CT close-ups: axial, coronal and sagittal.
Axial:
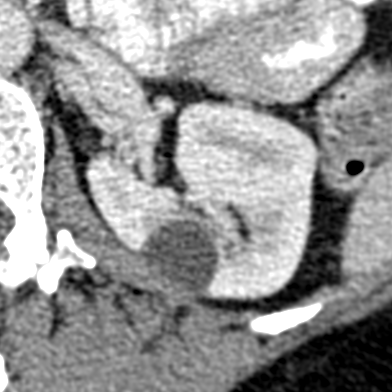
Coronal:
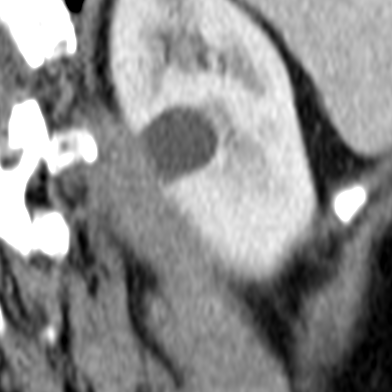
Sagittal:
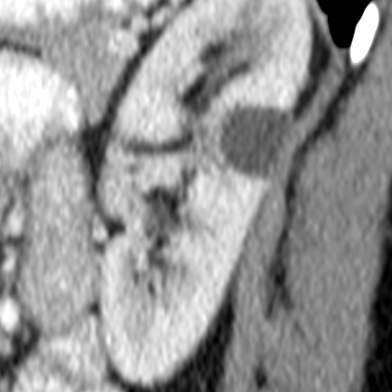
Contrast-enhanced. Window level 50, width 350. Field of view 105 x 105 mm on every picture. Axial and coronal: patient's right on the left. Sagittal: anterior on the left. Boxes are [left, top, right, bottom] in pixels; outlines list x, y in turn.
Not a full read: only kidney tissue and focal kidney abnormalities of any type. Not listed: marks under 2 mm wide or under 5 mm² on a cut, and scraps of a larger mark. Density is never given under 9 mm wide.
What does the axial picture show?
Left kidney tissue: in two parts, outline [103, 154, 122, 162, 135, 175, 142, 180, 147, 180, 158, 190, 169, 191, 174, 204, 185, 213, 185, 219, 168, 221, 149, 232, 138, 251, 126, 244, 102, 217, 92, 195, 89, 167] and outline [209, 101, 217, 106, 249, 108, 255, 113, 261, 113, 281, 121, 298, 131, 315, 150, 317, 162, 312, 175, 310, 227, 307, 231, 302, 259, 295, 268, 292, 279, 284, 287, 272, 291, 265, 298, 223, 300, 205, 294, 217, 274, 220, 265, 220, 251, 215, 246, 210, 231, 198, 221, 188, 218, 188, 213, 195, 211, 200, 202, 179, 169, 177, 124, 184, 109, 200, 106], at the level of its mid portion.
The left kidney has a lesion of 22 mm, posteromedial part, outline [185, 218, 204, 224, 210, 230, 215, 245, 220, 250, 220, 266, 217, 275, 212, 285, 199, 295, 185, 295, 175, 288, 162, 285, 138, 256, 138, 250, 148, 232, 167, 221, 180, 221]; mean about 5 HU, close to water in density.
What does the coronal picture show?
Left kidney tissue: outline [114, 0, 227, 0, 252, 19, 279, 48, 289, 75, 297, 110, 298, 124, 311, 172, 315, 208, 313, 223, 305, 241, 287, 257, 273, 275, 261, 277, 242, 275, 232, 266, 225, 264, 169, 196, 169, 188, 182, 177, 195, 174, 216, 155, 219, 137, 211, 119, 191, 108, 180, 106, 162, 109, 152, 117, 143, 134, 137, 132, 133, 123, 121, 111, 112, 74, 110, 45].
Lesion of the left kidney, medial part, 22 mm, outline [174, 106, 193, 108, 197, 112, 207, 115, 213, 120, 220, 138, 216, 156, 204, 168, 194, 175, 185, 176, 175, 185, 167, 186, 153, 173, 140, 138, 155, 113, 162, 108].
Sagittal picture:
Left kidney tissue: in two parts, outline [197, 0, 305, 0, 311, 25, 313, 50, 308, 71, 292, 111, 284, 108, 259, 108, 247, 103, 237, 103, 221, 121, 220, 139, 224, 155, 238, 174, 263, 181, 263, 195, 248, 224, 232, 268, 229, 287, 209, 329, 194, 347, 193, 352, 171, 375, 150, 386, 141, 386, 118, 375, 110, 361, 108, 352, 103, 346, 101, 338, 101, 266, 104, 249, 115, 238, 119, 230, 124, 229, 128, 235, 141, 238, 149, 244, 153, 260, 157, 264, 164, 262, 166, 249, 182, 226, 185, 205, 193, 183, 212, 161, 207, 116, 212, 93, 223, 91, 239, 80, 249, 71, 250, 64, 254, 61, 248, 57, 227, 56, 230, 44, 238, 42, 233, 37, 226, 38, 203, 56, 204, 76, 188, 91, 188, 102, 182, 111, 184, 121, 180, 132, 169, 139, 156, 141, 132, 152, 125, 152, 117, 147, 118, 109, 141, 60, 173, 21] and [100, 145, 133, 230].
The left kidney has a lesion of 22 mm, posterior part, outline [238, 102, 249, 103, 257, 107, 282, 107, 293, 115, 291, 139, 279, 154, 272, 175, 265, 180, 254, 180, 235, 173, 224, 157, 220, 141, 220, 121].
Axial [136, 216, 222, 297], coronal [138, 104, 222, 188] and sagittal [218, 100, 295, 182] show the same lesion: left kidney, posteromedial part, at the junction of the mid portion and upper pole, 22 mm wide, 21 mm deep and 21 mm tall on these cuts.